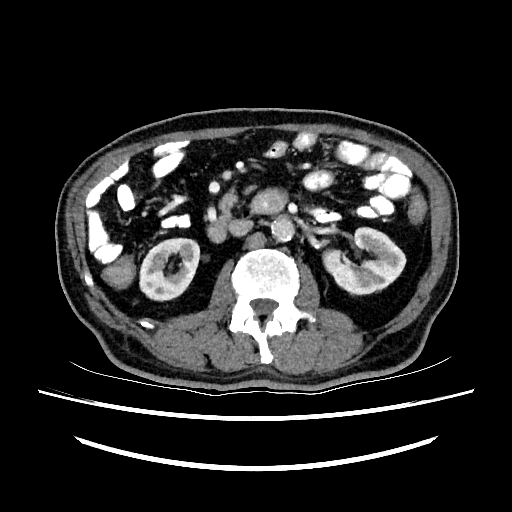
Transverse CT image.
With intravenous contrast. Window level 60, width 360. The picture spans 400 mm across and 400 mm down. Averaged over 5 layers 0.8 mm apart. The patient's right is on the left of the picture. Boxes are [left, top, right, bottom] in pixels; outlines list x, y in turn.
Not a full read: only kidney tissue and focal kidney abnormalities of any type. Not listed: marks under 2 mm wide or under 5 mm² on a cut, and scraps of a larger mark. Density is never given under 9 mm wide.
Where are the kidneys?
Right kidney tissue: outline [172, 238, 188, 238, 191, 239, 190, 240, 193, 243, 196, 241, 197, 245, 199, 245, 200, 259, 196, 272, 189, 285, 181, 295, 166, 300, 151, 298, 149, 295, 146, 295, 144, 293, 140, 284, 141, 269, 148, 254, 153, 249, 167, 242, 165, 240]. Left kidney tissue: outline [360, 227, 370, 227, 386, 234, 394, 240, 396, 244, 405, 253, 407, 258, 403, 272, 394, 283, 389, 285, 386, 289, 381, 292, 370, 294, 368, 296, 350, 295, 350, 293, 345, 291, 335, 282, 334, 278, 327, 272, 323, 264, 323, 253, 327, 249, 338, 249, 341, 253, 340, 258, 343, 264, 346, 266, 361, 266, 365, 261, 378, 261, 381, 258, 379, 256, 373, 255, 362, 249, 357, 248, 355, 241, 355, 231], at the level of its mid portion.
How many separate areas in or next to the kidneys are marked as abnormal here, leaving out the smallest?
None.
No focal abnormality is recorded in either kidney on this cut.